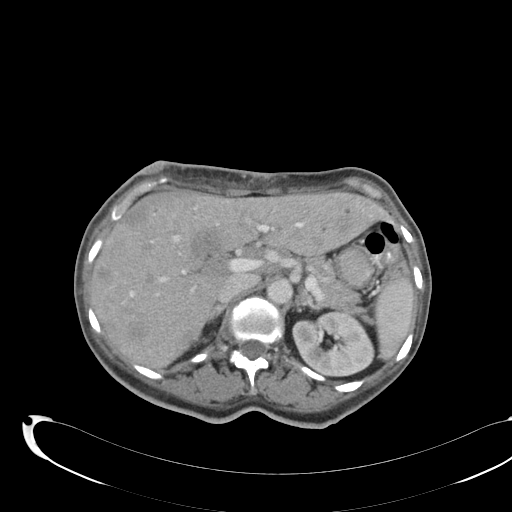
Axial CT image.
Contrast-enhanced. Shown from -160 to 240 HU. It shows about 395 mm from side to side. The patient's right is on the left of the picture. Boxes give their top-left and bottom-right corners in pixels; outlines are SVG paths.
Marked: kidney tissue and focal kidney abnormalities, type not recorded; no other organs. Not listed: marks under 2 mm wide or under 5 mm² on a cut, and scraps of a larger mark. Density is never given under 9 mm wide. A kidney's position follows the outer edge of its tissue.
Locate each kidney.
No right kidney on this image. Left kidney tissue: outline M332 311H341L354 319L362 327V329L371 340L374 350L373 360L366 368L358 373L352 375L320 374L312 369L302 356L297 346L293 333V328L296 324L299 322H314L317 326L320 318L324 315L330 314Z.
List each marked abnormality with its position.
None to list on this cut.